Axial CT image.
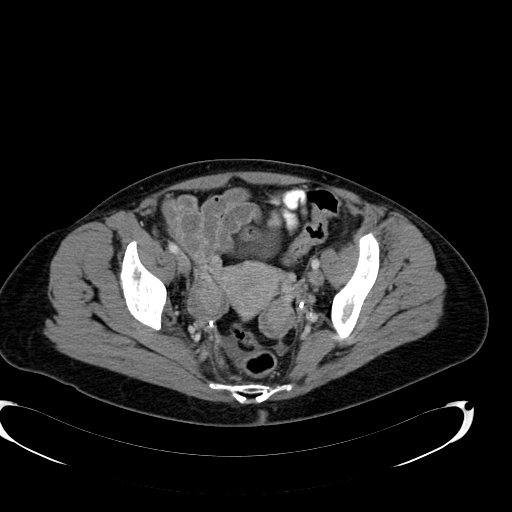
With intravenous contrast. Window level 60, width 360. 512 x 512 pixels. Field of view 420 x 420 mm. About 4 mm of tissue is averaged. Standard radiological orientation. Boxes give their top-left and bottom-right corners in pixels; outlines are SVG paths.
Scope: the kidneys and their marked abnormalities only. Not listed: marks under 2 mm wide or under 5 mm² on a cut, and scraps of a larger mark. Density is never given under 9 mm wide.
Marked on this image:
No kidney is on this slice, which lies roughly 14 cm below the level of the kidneys.